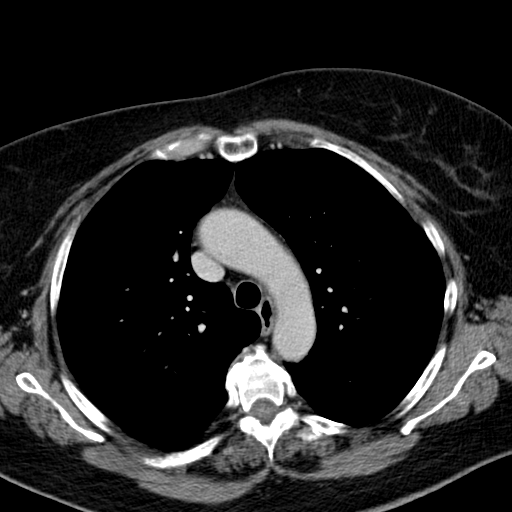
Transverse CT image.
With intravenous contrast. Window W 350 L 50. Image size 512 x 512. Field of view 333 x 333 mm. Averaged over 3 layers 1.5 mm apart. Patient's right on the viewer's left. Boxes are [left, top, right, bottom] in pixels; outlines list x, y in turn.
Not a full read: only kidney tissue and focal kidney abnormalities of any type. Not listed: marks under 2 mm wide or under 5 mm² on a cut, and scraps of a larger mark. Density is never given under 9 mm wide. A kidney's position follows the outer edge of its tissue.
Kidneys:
This slice is roughly 17 cm above the level of the kidneys and shows no kidney.